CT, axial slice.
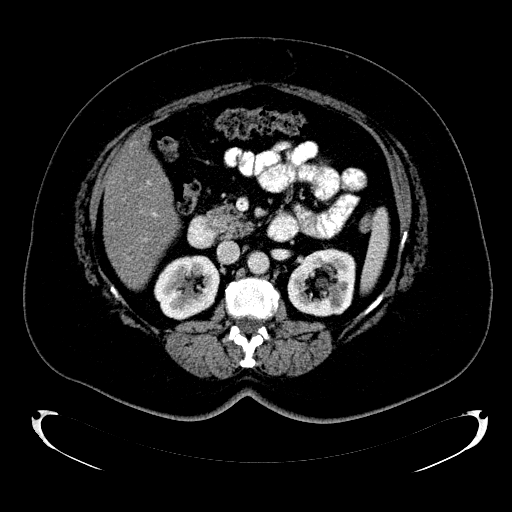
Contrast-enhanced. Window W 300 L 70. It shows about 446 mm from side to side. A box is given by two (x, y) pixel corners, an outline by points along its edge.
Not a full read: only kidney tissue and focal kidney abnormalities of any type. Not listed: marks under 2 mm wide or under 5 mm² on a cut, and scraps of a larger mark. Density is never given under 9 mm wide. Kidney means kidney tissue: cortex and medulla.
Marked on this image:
Right kidney (153, 254)-(221, 321). Left kidney (286, 247)-(357, 318).
Marked area at the sinus of the left kidney, at (318, 277)-(328, 288); only its edge is cut here; lesion or part of the collecting system, not told apart. 10 x 8 mm abnormality of the left kidney, posterolateral part, at (329, 298)-(343, 309). 9 x 7 mm abnormality of the left kidney, lateral part, at (340, 280)-(350, 292).